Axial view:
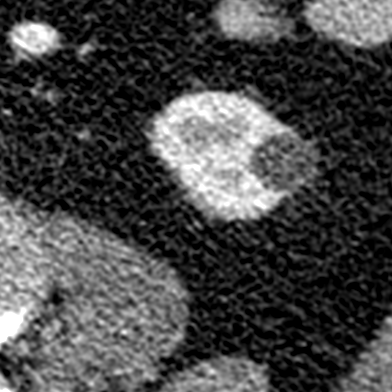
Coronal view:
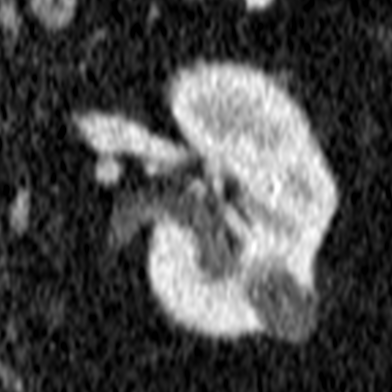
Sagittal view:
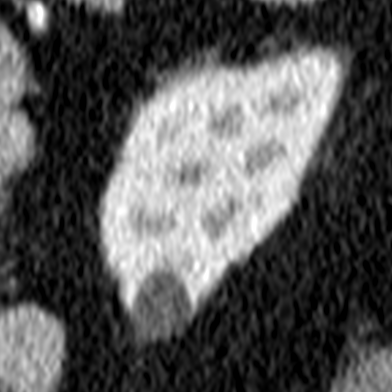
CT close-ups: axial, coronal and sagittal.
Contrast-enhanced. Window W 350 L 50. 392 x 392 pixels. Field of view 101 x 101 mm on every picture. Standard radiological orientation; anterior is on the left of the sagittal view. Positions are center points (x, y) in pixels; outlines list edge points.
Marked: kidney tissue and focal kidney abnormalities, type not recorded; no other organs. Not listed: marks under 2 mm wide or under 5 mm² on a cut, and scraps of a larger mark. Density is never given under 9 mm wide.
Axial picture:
Left kidney tissue: outline (193, 91) (242, 94) (245, 99) (260, 103) (272, 118) (289, 127) (283, 135) (270, 135) (259, 146) (256, 146) (249, 164) (252, 172) (265, 184) (270, 184) (278, 189) (291, 190) (291, 195) (275, 211) (262, 214) (259, 219) (217, 219) (214, 214) (204, 211) (201, 206) (190, 203) (189, 197) (181, 191) (178, 180) (171, 176) (170, 170) (162, 164) (159, 153) (151, 145) (151, 125) (156, 122) (159, 114) (166, 110) (170, 103) (178, 100) (182, 94), at the level of its lower third.
- The left kidney has a lesion of 1.8 x 1.5 cm, lateral part, outline (288, 130) (295, 130) (302, 140) (317, 149) (317, 170) (305, 184) (295, 189) (277, 189) (260, 181) (249, 169) (249, 163) (252, 160) (252, 152) (255, 146) (258, 146) (269, 135) (282, 135); about 5 HU inside, close to water in density, hypodense to the adjacent parenchyma (155 HU).
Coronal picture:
Left kidney tissue: outline (208, 64) (253, 66) (274, 78) (303, 113) (309, 131) (320, 147) (326, 165) (331, 171) (336, 189) (336, 204) (330, 224) (325, 229) (314, 259) (314, 294) (308, 295) (292, 274) (283, 267) (256, 269) (249, 277) (247, 295) (265, 330) (231, 342) (196, 331) (174, 316) (160, 303) (150, 279) (150, 243) (158, 222) (163, 218) (172, 217) (190, 229) (202, 260) (210, 268) (220, 269) (223, 267) (232, 258) (238, 247) (235, 217) (243, 212) (239, 190) (231, 181) (217, 182) (213, 180) (204, 158) (180, 130) (175, 113) (171, 108) (172, 86) (178, 76) (191, 66).
2.2 x 1.6 cm lesion of the left kidney, lateral lower third, outline (259, 267) (287, 268) (309, 295) (319, 298) (315, 312) (315, 324) (300, 340) (291, 342) (277, 335) (270, 327) (262, 325) (251, 307) (247, 298) (247, 282) (253, 270).
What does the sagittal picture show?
Left kidney tissue: outline (301, 50) (332, 54) (343, 72) (340, 79) (339, 96) (331, 119) (288, 212) (257, 248) (231, 265) (197, 312) (190, 307) (181, 278) (170, 267) (154, 270) (142, 285) (134, 304) (131, 307) (125, 306) (120, 282) (105, 258) (102, 206) (104, 194) (114, 170) (119, 164) (124, 142) (138, 112) (159, 89) (171, 84) (181, 76) (191, 75) (207, 68) (247, 68).
- Lesion of the left kidney, lower third, 2.0 x 1.5 cm, outline (160, 267) (172, 267) (180, 275) (186, 287) (192, 317) (166, 337) (142, 339) (138, 336) (135, 324) (130, 318) (130, 309) (147, 276) (154, 269).
The lesion at center (283, 159) (axial), center (283, 304) (coronal) and center (161, 303) (sagittal) is one and the same: left kidney, lateral lower third, transverse 19 mm, AP 16 mm, craniocaudal 19 mm.